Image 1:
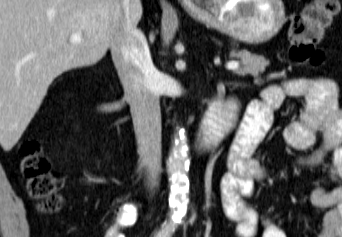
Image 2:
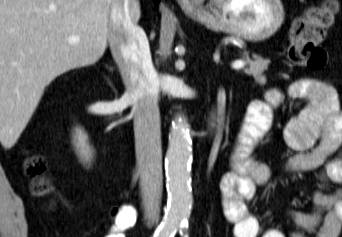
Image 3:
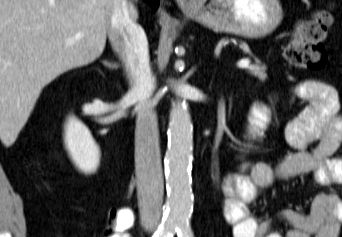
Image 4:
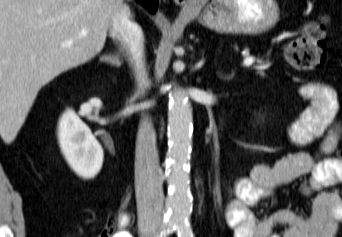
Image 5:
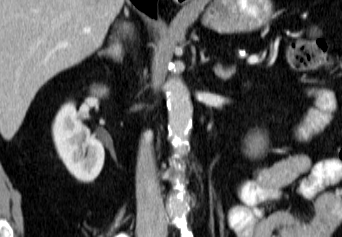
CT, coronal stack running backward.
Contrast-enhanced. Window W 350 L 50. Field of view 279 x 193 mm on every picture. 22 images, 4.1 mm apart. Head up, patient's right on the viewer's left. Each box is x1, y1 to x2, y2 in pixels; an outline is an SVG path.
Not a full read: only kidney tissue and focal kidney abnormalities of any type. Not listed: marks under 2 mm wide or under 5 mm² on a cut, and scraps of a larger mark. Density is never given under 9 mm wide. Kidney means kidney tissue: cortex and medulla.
Right kidney: first seen on image 2. The left kidney comes into view on image 5. No focal abnormality is marked on images 1 to 5.
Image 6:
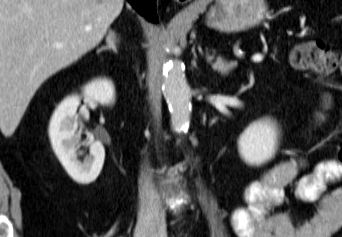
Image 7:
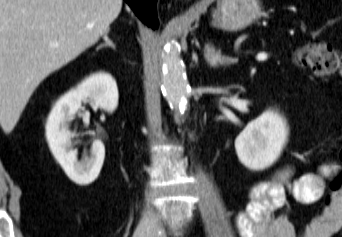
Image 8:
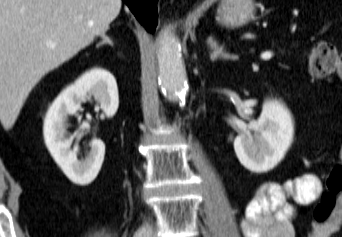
Image 6: right kidney x1=47 y1=77 x2=116 y2=187 and left kidney x1=236 y1=116 x2=280 y2=168. A focal abnormality on the right continues beyond image 8.
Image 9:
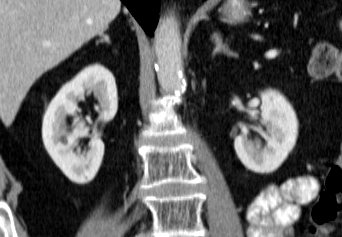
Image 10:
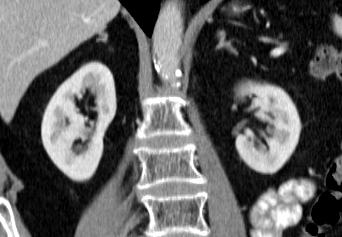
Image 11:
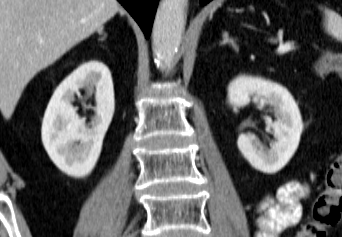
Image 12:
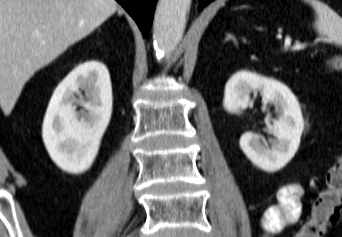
On image 11, right kidney x1=39 y1=57 x2=117 y2=180 and left kidney x1=226 y1=73 x2=306 y2=176. The right kidney has a focal abnormality of 9 by 7 mm, at the junction of the lower pole and mid portion, seen from image 8 to 9; on image 9 it is at x1=58 y1=134 x2=69 y2=146.
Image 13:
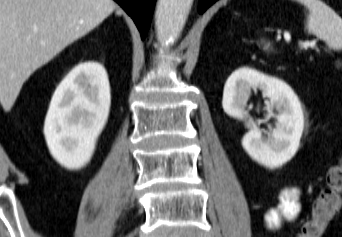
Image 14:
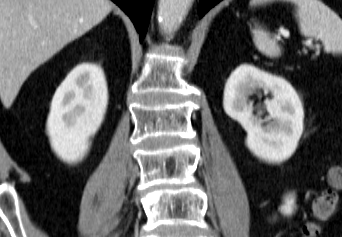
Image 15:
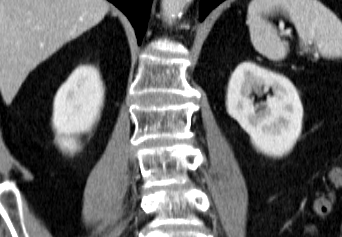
On image 15, right kidney x1=51 y1=64 x2=105 y2=155 and left kidney x1=225 y1=59 x2=305 y2=159. No focal abnormality is marked on images 13 to 15.
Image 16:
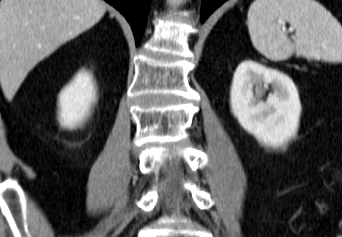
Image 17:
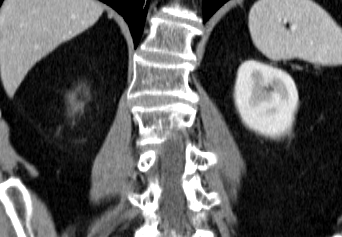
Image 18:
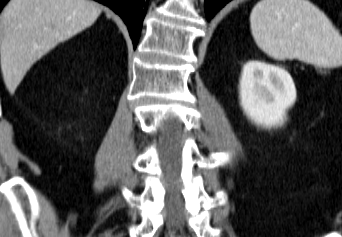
On image 16, right kidney x1=57 y1=69 x2=98 y2=130 and left kidney x1=229 y1=57 x2=303 y2=149. Images 16 to 18: no focal abnormality recorded. The right kidney ends on image 16.
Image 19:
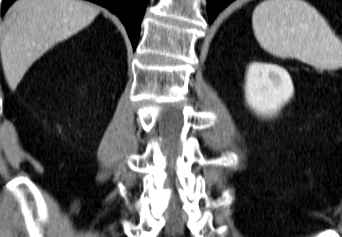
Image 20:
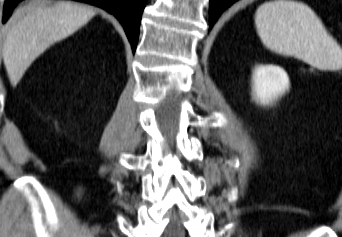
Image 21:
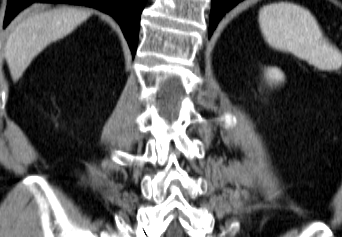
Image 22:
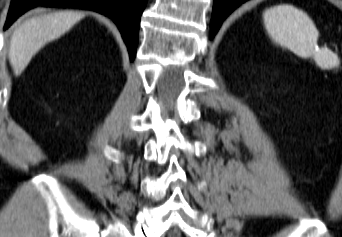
Image 19: left kidney x1=243 y1=60 x2=295 y2=118. Images 19 to 22: no focal abnormality recorded. The left kidney ends on image 21.
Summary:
The right kidney measures about 10.5 cm from pole to pole (tissue volume about 140 mL), with one marked focal abnormality seen on these images.
The left kidney measures about 10 cm from pole to pole (tissue volume about 140 mL), with no marked focal abnormalities.